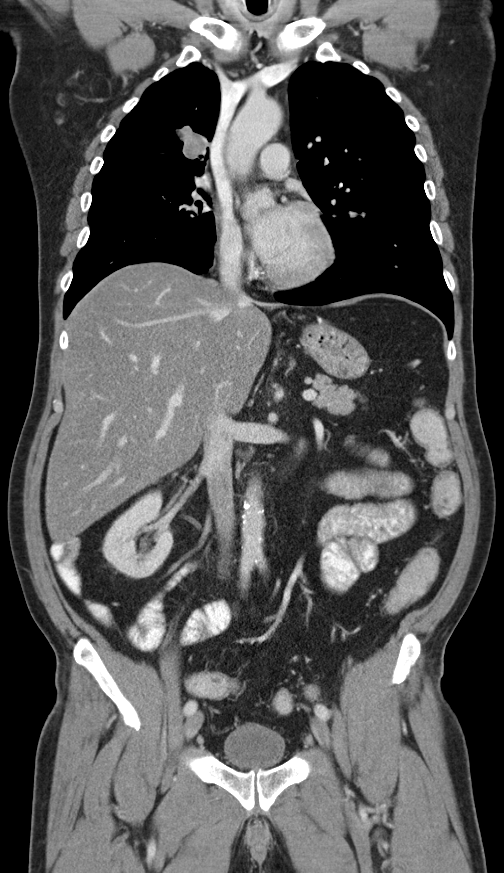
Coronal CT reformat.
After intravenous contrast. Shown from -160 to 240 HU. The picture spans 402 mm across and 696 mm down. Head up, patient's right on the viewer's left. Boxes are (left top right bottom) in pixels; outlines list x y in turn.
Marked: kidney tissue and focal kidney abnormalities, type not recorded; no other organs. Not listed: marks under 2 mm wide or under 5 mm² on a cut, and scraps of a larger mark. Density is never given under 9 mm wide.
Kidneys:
Right kidney (101 490 175 580). No left kidney on this image.
No focal abnormality is marked in the right kidney on this image.